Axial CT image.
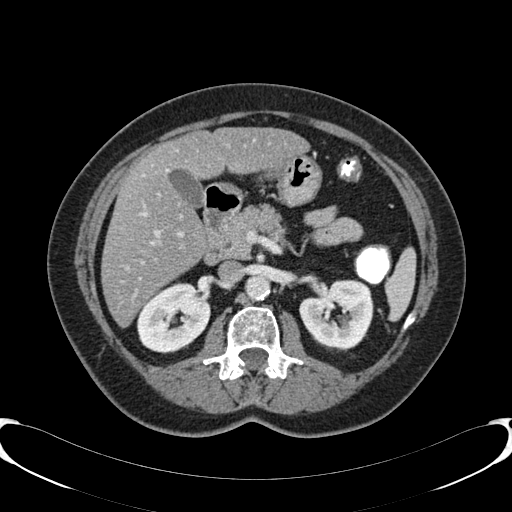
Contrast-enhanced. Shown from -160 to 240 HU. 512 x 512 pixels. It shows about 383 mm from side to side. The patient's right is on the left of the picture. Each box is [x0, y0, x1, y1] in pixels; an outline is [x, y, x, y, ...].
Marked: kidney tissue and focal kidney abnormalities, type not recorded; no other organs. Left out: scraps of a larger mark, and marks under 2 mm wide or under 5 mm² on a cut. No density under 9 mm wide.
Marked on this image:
Right kidney tissue: outline [177, 284, 194, 285, 197, 298, 209, 304, 210, 317, 204, 331, 192, 342, 178, 350, 171, 352, 156, 352, 149, 349, 142, 343, 138, 331, 138, 319, 144, 306, 148, 301, 168, 287]. Left kidney tissue: outline [342, 280, 355, 280, 366, 285, 371, 293, 374, 303, 372, 322, 365, 336, 358, 344, 348, 349, 330, 347, 318, 341, 306, 328, 299, 313, 300, 304, 304, 300, 309, 298, 324, 300, 325, 307, 322, 316, 329, 322, 334, 323, 338, 327, 340, 327, 351, 318, 351, 314, 348, 310, 344, 310, 335, 301, 331, 301, 329, 305, 327, 294, 328, 290, 335, 282].
No lesion is recorded in either kidney on this cut.